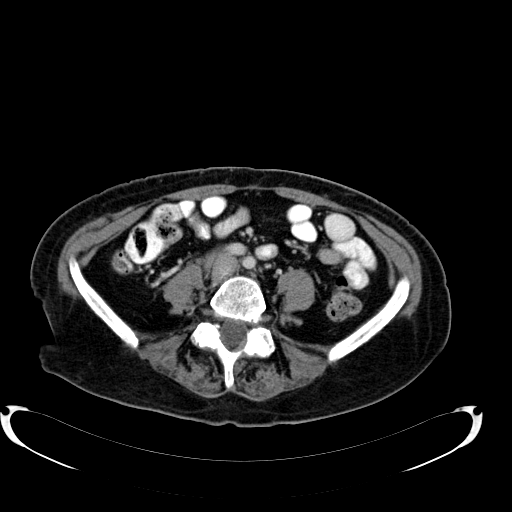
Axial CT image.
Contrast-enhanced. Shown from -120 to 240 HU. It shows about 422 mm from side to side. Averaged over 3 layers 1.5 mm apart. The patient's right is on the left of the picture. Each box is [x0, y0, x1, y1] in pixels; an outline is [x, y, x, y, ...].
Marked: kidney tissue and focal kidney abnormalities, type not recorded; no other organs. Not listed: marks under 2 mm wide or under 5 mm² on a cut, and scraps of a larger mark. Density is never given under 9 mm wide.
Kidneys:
The slice lies below the level of the kidneys, by about 4 cm; no kidney tissue is cut.